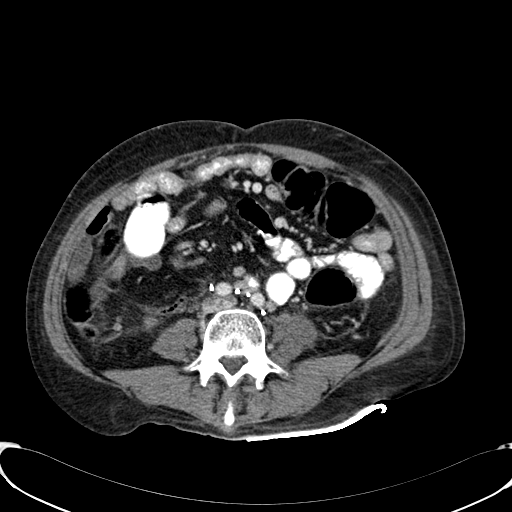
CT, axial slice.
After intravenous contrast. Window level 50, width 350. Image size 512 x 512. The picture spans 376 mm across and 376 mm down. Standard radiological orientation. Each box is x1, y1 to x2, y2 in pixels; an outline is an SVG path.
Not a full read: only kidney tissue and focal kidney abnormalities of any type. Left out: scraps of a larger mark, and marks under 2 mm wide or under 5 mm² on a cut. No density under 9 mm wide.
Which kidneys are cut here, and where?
No kidney is on this slice, which lies less than 3 cm below the level of the kidneys.
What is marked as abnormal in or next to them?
None.